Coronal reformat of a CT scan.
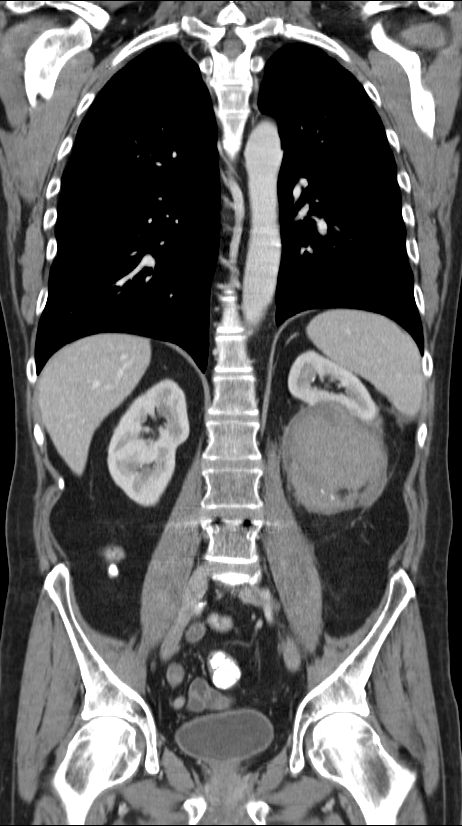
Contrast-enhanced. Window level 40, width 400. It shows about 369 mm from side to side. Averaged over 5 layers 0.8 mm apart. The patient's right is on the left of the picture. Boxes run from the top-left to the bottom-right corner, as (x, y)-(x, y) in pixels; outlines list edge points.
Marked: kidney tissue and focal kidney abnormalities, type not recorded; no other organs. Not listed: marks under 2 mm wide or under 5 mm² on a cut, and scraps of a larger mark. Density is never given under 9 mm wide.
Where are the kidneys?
Right kidney tissue: (106, 378)-(192, 508). Left kidney tissue: outline (306, 351) (315, 351) (335, 362) (342, 368) (349, 370) (365, 386) (374, 403) (378, 407) (379, 414) (376, 415) (373, 419) (364, 420) (360, 419) (357, 413) (346, 409) (342, 405) (342, 402) (339, 400) (319, 400) (314, 406) (309, 406) (296, 398) (288, 387) (290, 370) (296, 358).
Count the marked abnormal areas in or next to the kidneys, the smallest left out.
One.
Focal lesion of the left kidney, 96 mm, outline (318, 400) (341, 400) (342, 404) (347, 409) (358, 413) (358, 416) (361, 419) (365, 420) (372, 419) (375, 417) (375, 415) (380, 415) (381, 424) (384, 429) (383, 452) (387, 461) (387, 482) (372, 505) (363, 505) (361, 504) (360, 500) (357, 500) (351, 509) (347, 509) (336, 513) (323, 514) (314, 511) (309, 511) (302, 503) (298, 501) (297, 495) (293, 488) (290, 486) (287, 469) (284, 461) (285, 460) (283, 457) (284, 432) (302, 406) (312, 406); about 55 HU inside, hypodense to the adjacent parenchyma (125 HU).
No focal lesion is recorded in the right kidney on this cut.